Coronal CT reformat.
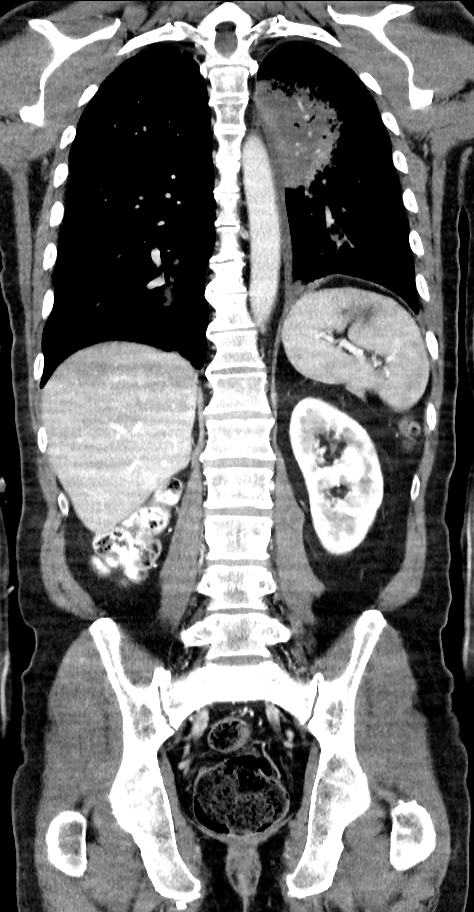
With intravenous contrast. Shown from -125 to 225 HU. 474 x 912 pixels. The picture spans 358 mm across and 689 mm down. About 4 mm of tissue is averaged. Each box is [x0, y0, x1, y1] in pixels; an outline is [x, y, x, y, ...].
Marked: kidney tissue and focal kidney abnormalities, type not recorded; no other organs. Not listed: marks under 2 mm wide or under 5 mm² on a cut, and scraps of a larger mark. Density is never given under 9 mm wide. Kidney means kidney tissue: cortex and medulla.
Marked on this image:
There is no right kidney. Left kidney tissue: outline [307, 398, 319, 400, 340, 410, 355, 420, 366, 431, 374, 449, 370, 452, 376, 453, 383, 477, 382, 500, 369, 529, 366, 532, 364, 538, 356, 547, 351, 551, 343, 554, 335, 554, 330, 552, 323, 545, 316, 533, 313, 525, 311, 507, 309, 505, 308, 493, 305, 486, 304, 478, 295, 458, 291, 444, 290, 426, 292, 413, 296, 405, 303, 399].
Focal abnormality of the left kidney, at [368, 448, 377, 455]; seen only at its margin on this cut.